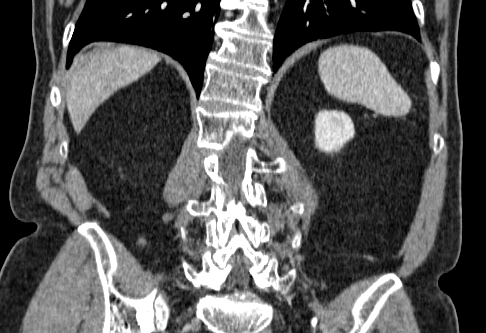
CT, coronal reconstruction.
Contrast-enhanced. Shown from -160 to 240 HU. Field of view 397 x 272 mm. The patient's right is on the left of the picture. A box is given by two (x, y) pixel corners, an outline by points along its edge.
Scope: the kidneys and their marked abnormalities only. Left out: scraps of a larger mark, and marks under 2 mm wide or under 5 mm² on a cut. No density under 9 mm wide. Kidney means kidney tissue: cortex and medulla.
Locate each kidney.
The right kidney is not seen on this cut. Left kidney tissue: outline (321, 110) (339, 110) (341, 112) (344, 112) (350, 116) (355, 127) (355, 135) (352, 140) (337, 152) (324, 152) (315, 143) (315, 116).
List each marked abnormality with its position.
The left kidney shows no marked abnormality here.